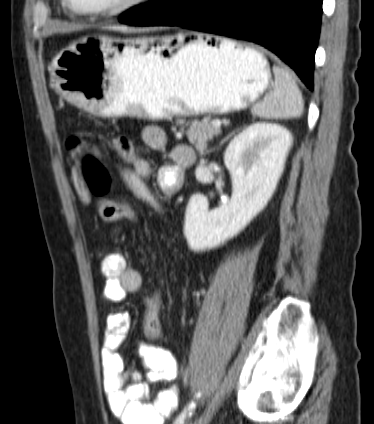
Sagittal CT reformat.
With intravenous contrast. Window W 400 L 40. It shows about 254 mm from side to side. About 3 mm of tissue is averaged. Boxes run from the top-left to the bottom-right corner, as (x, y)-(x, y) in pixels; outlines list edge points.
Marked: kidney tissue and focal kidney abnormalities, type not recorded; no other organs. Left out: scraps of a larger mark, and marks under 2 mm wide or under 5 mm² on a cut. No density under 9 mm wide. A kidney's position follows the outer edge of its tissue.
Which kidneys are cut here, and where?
The left renal parenchyma is at (181, 119)-(293, 252).
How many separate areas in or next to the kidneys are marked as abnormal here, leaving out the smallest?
None.
No focal abnormality is marked in the left kidney on this image.